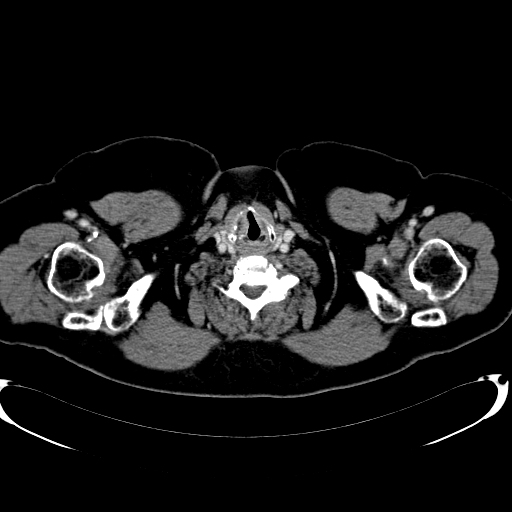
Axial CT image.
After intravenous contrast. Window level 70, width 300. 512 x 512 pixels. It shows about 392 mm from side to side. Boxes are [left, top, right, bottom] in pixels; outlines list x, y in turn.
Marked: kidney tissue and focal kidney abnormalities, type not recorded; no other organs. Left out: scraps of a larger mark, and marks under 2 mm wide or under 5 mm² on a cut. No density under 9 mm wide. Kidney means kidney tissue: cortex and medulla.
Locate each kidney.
No kidney is on this slice, which lies roughly 24 cm above the level of the kidneys.
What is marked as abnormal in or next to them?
None.